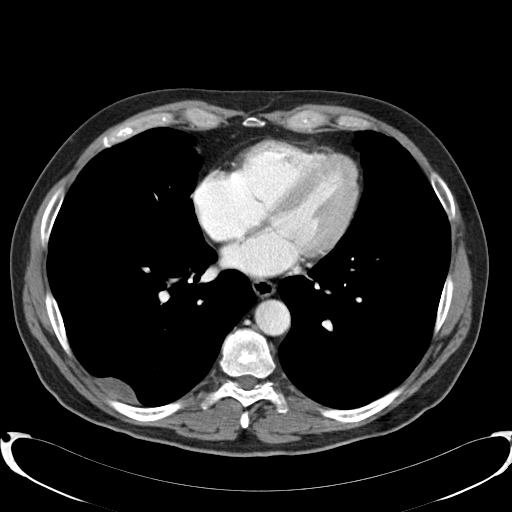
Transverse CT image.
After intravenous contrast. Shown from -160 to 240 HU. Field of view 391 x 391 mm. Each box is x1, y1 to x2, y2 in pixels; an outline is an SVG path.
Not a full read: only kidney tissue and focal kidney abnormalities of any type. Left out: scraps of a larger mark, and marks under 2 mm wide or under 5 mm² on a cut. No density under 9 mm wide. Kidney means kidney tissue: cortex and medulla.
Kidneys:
No kidney is on this slice, which lies about 12 cm above the level of the kidney.